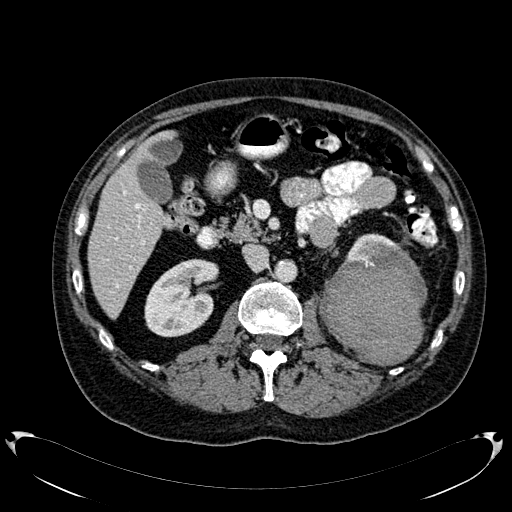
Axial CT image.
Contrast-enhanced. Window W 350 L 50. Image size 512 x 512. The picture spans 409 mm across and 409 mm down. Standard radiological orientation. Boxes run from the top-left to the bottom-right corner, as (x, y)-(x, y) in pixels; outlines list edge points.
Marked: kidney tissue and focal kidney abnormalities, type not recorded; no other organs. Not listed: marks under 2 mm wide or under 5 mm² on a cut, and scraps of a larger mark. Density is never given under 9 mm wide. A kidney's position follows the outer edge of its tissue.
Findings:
Right kidney tissue: outline (193, 259) (204, 260) (205, 262) (215, 264) (218, 267) (217, 278) (214, 280) (206, 280) (202, 283) (197, 283) (194, 279) (190, 284) (189, 290) (189, 298) (196, 297) (198, 294) (208, 294) (213, 299) (212, 313) (200, 327) (193, 330) (192, 332) (179, 335) (178, 337) (161, 337) (160, 335) (154, 333) (152, 330) (148, 328) (145, 319) (146, 299) (148, 298) (151, 288) (158, 281) (161, 275) (167, 272) (168, 270) (176, 267) (178, 264), cut through its mid portion. Left kidney tissue: outline (365, 235) (378, 235) (385, 237) (387, 239) (399, 244) (402, 249) (389, 247) (382, 252) (376, 254) (373, 258) (374, 265) (372, 267) (366, 267) (363, 263) (355, 260) (347, 260) (348, 254) (353, 245) (361, 236).
95 x 84 mm focal abnormality of the left kidney, outline (388, 247) (403, 249) (412, 259) (422, 277) (424, 278) (426, 285) (426, 300) (425, 298) (424, 303) (423, 301) (421, 305) (421, 325) (423, 330) (423, 338) (419, 343) (415, 353) (409, 359) (400, 363) (389, 366) (379, 366) (366, 362) (359, 352) (355, 349) (340, 344) (341, 343) (330, 334) (325, 326) (324, 317) (321, 315) (321, 300) (322, 303) (324, 287) (327, 281) (344, 262) (347, 260) (356, 260) (364, 263) (367, 267) (371, 267) (374, 264) (374, 255); about 60 HU inside, lower than the kidney tissue beside it (about 100 HU).
The right kidney shows no marked focal abnormality here.